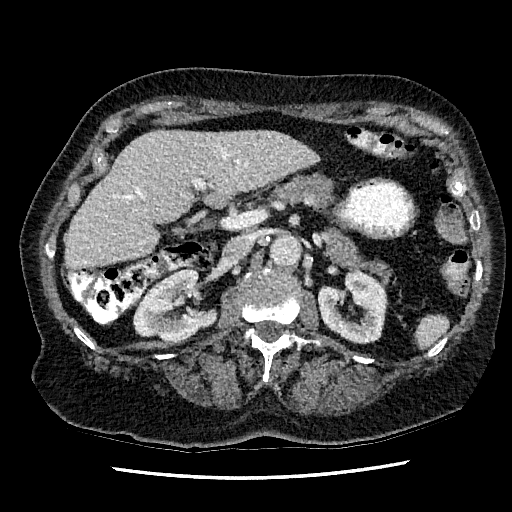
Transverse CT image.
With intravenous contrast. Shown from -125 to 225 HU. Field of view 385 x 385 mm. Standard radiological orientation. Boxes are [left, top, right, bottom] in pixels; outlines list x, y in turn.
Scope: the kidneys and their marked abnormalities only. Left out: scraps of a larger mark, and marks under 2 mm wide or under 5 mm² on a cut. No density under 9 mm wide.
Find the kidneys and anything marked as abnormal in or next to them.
Right kidney [132, 267, 218, 345], cut through its middle third. The left renal parenchyma is at [317, 271, 388, 345].
No focal abnormality is marked in either kidney on this image.